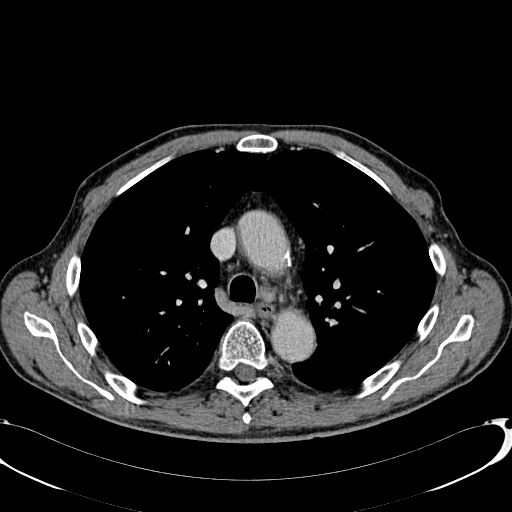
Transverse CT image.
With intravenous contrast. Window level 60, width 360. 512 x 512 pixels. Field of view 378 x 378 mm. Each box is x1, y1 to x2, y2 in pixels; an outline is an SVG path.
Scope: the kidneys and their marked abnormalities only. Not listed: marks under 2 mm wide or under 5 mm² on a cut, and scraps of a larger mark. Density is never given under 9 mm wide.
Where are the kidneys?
The slice lies above the level of the kidneys, by about 21 cm; no kidney tissue is cut.
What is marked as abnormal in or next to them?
None.